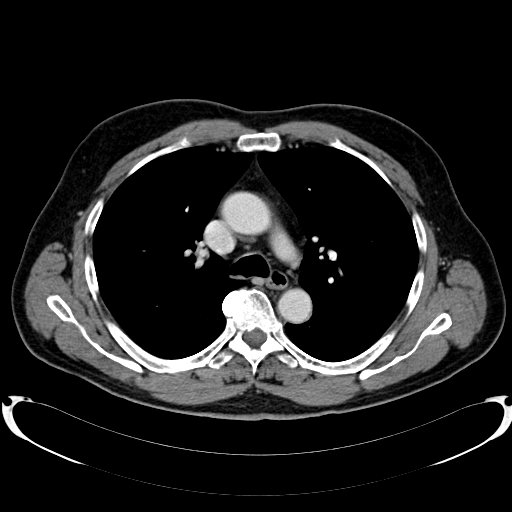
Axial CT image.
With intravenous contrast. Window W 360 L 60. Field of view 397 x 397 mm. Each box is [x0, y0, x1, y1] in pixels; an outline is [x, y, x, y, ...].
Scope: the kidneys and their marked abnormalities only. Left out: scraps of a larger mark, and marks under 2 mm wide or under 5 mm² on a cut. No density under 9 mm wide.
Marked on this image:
This slice is roughly 18 cm above the level of the kidneys and shows no kidney.